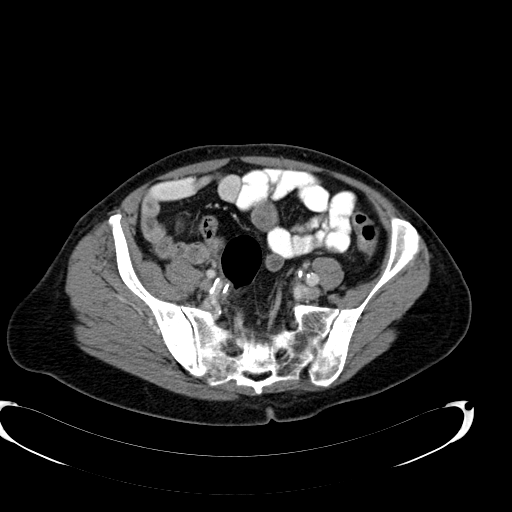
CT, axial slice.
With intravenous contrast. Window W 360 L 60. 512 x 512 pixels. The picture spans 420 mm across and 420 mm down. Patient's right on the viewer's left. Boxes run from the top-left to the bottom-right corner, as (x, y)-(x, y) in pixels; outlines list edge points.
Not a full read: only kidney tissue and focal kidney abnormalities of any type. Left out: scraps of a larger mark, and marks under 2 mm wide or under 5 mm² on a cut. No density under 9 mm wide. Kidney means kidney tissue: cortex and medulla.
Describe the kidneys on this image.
The slice lies below the level of the kidneys, by about 10 cm; no kidney tissue is cut.